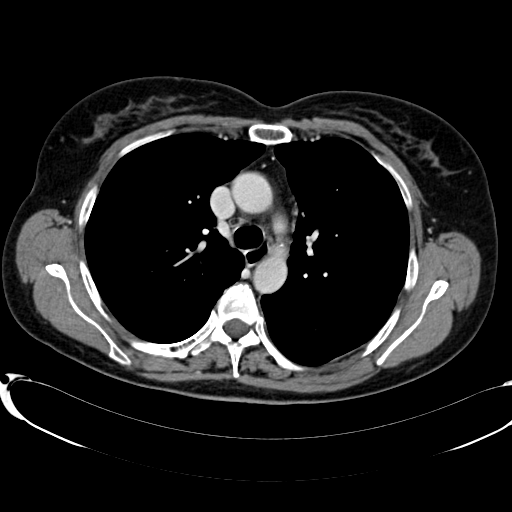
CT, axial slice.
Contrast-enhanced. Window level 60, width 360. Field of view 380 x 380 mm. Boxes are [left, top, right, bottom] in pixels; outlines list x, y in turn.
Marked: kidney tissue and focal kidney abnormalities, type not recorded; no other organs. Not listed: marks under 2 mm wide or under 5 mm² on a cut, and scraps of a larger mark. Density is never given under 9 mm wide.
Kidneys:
No kidney is on this slice, which lies about 20 cm above the level of the kidneys.